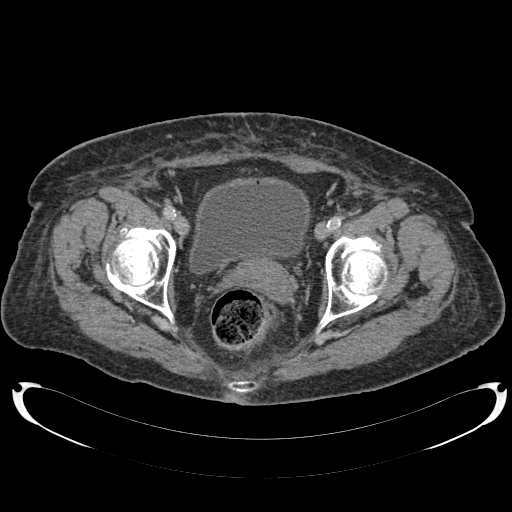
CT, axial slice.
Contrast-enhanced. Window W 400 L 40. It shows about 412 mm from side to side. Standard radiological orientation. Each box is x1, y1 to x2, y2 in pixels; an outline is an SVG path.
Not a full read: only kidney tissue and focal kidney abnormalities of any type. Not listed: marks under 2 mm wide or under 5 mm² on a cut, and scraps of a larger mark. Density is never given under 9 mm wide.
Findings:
This slice is roughly 14 cm below the level of the kidneys and shows no kidney.